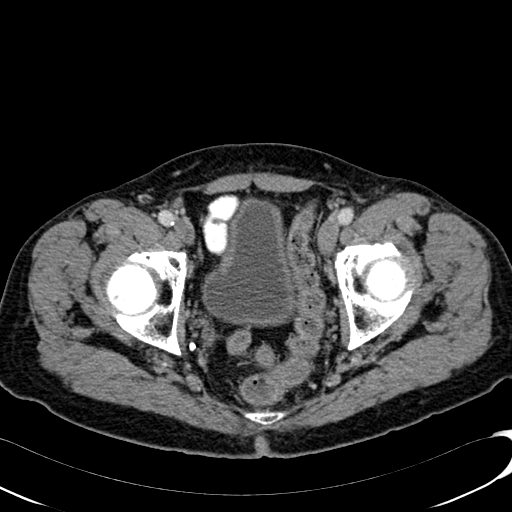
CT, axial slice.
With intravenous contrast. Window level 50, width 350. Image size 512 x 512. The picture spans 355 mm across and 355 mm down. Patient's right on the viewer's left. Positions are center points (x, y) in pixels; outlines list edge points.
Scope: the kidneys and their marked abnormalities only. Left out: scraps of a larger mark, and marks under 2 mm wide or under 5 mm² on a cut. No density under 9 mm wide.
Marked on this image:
This slice is about 15 cm below the level of the kidneys and shows no kidney.